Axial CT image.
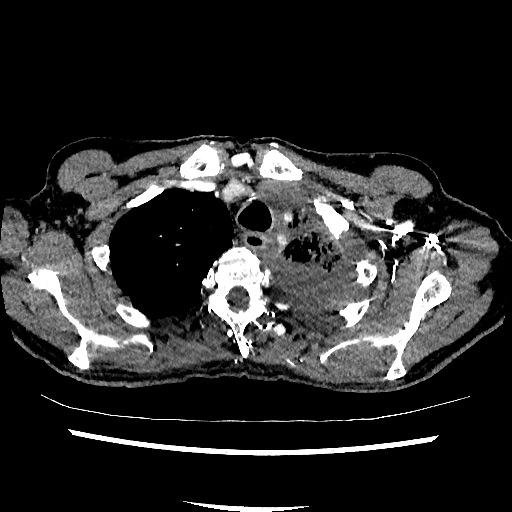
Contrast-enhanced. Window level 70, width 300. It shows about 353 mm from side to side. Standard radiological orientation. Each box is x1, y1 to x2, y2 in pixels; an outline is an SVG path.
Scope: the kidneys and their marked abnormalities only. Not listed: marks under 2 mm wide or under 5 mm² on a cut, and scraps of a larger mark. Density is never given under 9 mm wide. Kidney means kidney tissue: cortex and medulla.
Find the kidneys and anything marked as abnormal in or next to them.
No kidney is on this slice, which lies about 21 cm above the level of the kidneys.